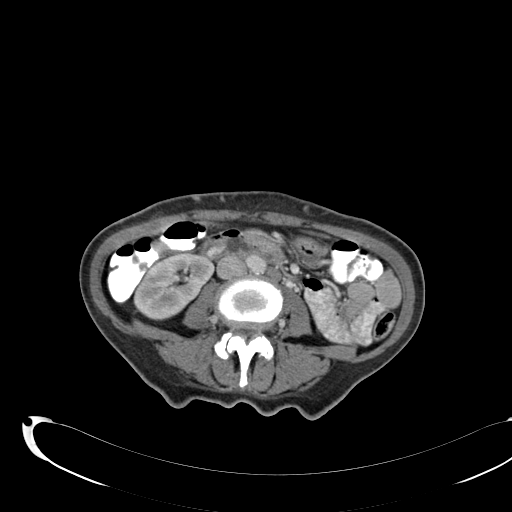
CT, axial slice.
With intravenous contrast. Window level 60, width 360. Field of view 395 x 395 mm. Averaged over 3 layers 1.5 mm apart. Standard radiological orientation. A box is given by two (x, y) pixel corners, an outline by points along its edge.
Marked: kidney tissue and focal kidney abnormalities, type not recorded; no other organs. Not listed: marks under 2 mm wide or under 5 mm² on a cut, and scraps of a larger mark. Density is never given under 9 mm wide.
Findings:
Right kidney tissue: (133, 253)-(216, 321). The left kidney is not seen on this cut.
No focal abnormality is recorded in the right kidney on this cut.